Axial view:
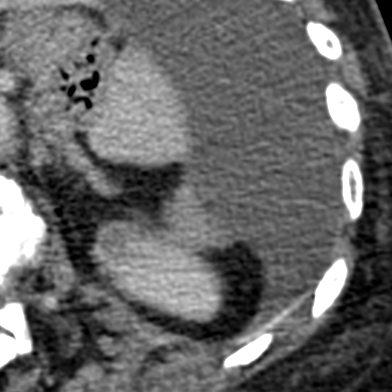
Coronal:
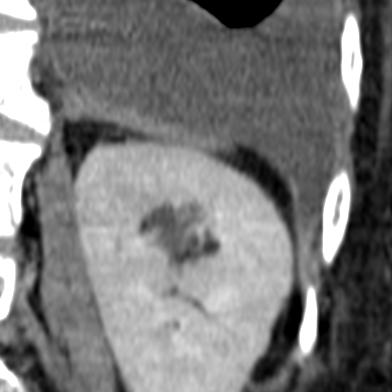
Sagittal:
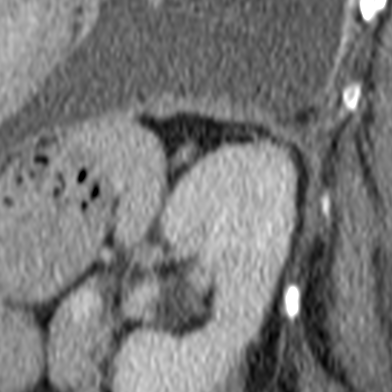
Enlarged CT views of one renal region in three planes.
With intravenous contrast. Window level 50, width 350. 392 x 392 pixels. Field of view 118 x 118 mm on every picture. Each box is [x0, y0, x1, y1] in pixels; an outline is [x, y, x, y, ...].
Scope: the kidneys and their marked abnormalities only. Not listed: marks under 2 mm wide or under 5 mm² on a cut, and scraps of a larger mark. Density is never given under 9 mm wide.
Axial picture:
Left kidney tissue: [88, 219, 231, 324]; the slice crosses its upper pole.
| Finding | Site and notes | Size | Density | Location |
|---|---|---|---|---|
| lesion, left kidney | anteromedial part | 9 mm | - | [101, 224, 128, 256] |
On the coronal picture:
Left kidney [71, 138, 297, 391].
| Finding | Site and notes | Size | Density | Location |
|---|---|---|---|---|
| lesion, left kidney | upper pole | - | - | [102, 135, 130, 149] |
| lesion, left kidney | - | 8 mm | - | [177, 201, 207, 226] |
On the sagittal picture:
Left kidney tissue: [106, 138, 302, 391] (cut off by the picture's edge).
| Finding | Site and notes | Size | Density | Location |
|---|---|---|---|---|
| lesion, left kidney | upper pole | - | - | [225, 135, 258, 150] |
The lesion at [101, 224, 128, 256] (axial), [102, 135, 130, 149] (coronal) and [225, 135, 258, 150] (sagittal) is one and the same: left kidney, anteromedial upper pole, axial size 9 mm.